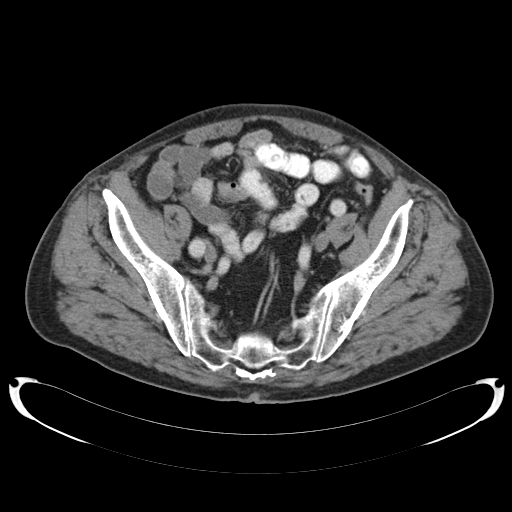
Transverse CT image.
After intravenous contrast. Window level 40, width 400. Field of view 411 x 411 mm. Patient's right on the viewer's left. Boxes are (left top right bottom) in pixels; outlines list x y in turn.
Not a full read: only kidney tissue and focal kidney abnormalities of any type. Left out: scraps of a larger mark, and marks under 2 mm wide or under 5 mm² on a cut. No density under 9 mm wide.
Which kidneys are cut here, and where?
The slice lies below the level of the kidneys, by roughly 9 cm; no kidney tissue is cut.
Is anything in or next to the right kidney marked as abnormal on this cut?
No.
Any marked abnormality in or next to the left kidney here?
No.